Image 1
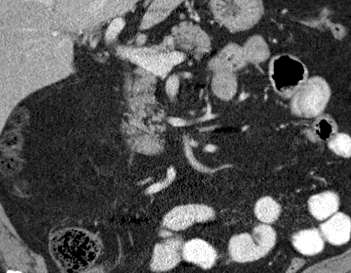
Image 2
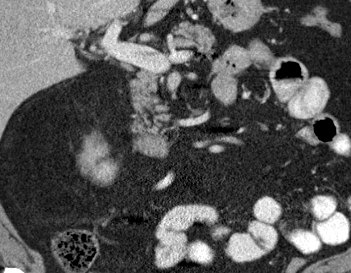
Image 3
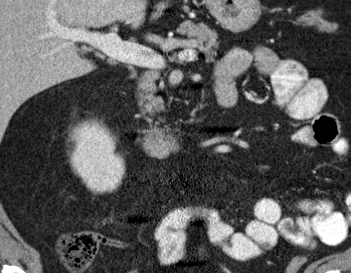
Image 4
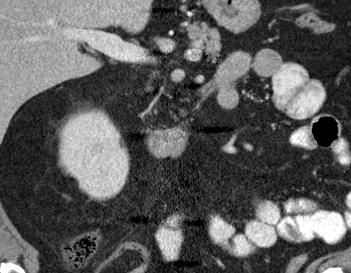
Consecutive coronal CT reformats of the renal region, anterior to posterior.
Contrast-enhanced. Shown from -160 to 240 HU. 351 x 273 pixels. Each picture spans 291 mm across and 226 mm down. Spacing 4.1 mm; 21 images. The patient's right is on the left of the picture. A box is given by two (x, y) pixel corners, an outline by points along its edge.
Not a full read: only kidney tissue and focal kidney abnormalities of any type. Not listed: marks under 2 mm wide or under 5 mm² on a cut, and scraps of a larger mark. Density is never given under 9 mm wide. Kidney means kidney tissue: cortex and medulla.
The right kidney comes into view on image 2. Image 2: right kidney (80, 141)-(116, 181). Images 1 to 4: no focal lesion recorded.
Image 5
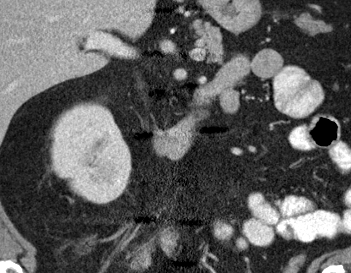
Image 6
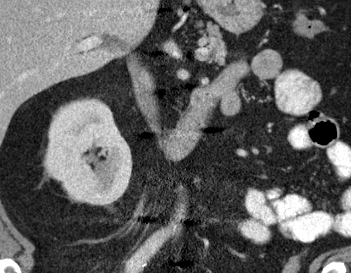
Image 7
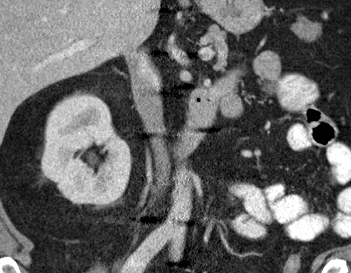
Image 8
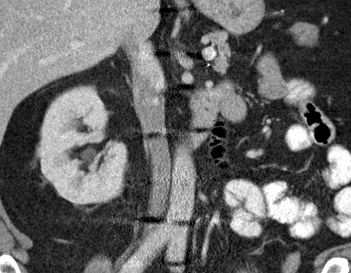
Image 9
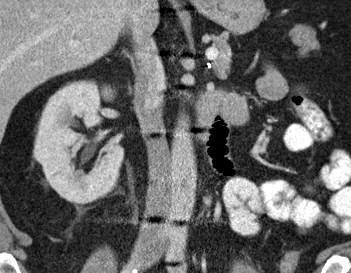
Image 8: right kidney (36, 85)-(129, 206).
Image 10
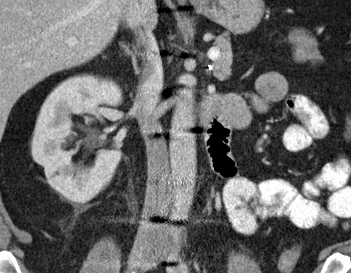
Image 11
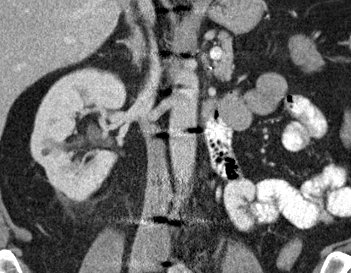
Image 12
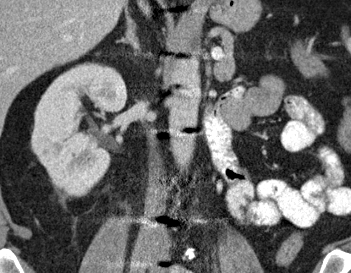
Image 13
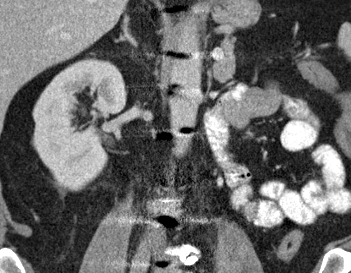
On image 12, right kidney (30, 62)-(128, 197). 6 mm focal lesion of the right kidney, lateral lower pole, seen on image 10, (54, 171)-(60, 176). The right kidney has a focal lesion of 10 mm, lateral part, at the junction of the lower pole and mid portion, seen on image 11, (40, 146)-(54, 157).
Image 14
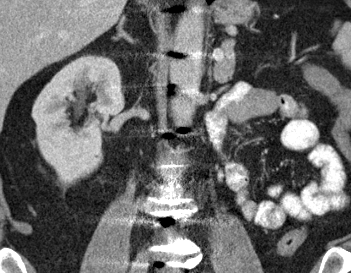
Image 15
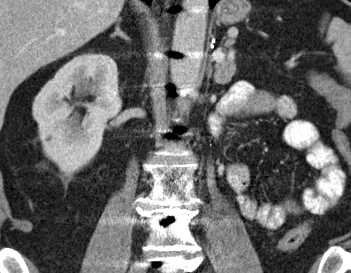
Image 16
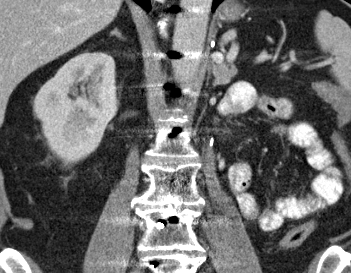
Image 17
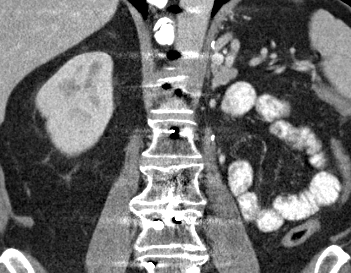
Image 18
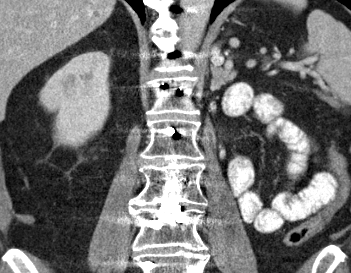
Image 17: right kidney (34, 47)-(115, 156). The right kidney has a focal lesion of 6 mm, posterolateral mid portion, seen on image 15, (45, 135)-(53, 142).
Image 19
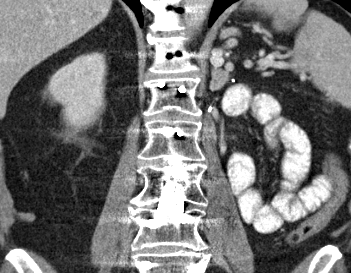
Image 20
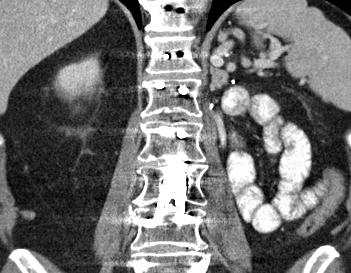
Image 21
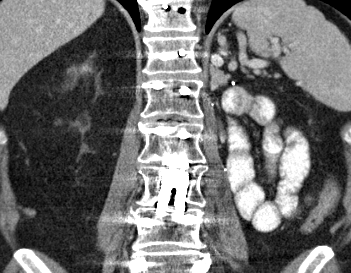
On image 20, right kidney (54, 58)-(102, 99). Images 19 to 21: no focal lesion recorded. Right kidney: last seen on image 20.
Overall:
Right kidney: about 14 cm long, about 290 mL of kidney tissue, three marked focal lesions.
The left renal fossa holds no kidney.